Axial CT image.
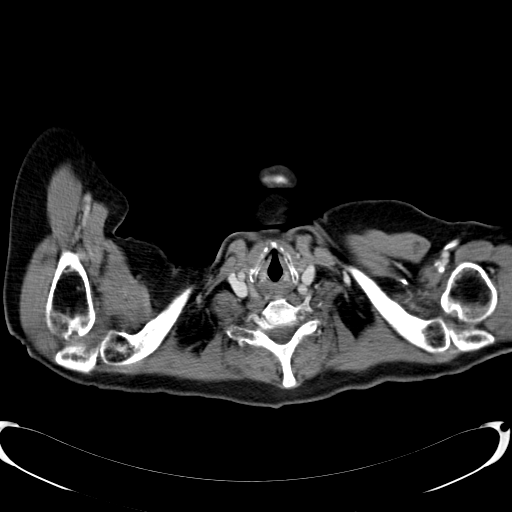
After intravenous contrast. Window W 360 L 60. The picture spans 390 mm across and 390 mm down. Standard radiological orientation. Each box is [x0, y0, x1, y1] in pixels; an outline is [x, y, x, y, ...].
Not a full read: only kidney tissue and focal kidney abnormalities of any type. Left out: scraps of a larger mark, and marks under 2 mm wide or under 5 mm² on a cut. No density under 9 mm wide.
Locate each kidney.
The slice lies above the level of the kidney, by roughly 28 cm; no kidney tissue is cut.
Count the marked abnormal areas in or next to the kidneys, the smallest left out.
None.